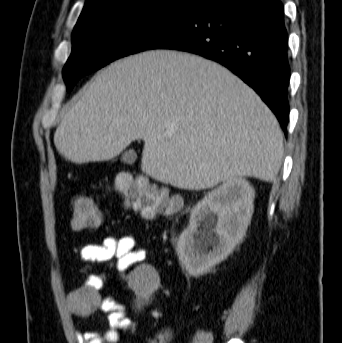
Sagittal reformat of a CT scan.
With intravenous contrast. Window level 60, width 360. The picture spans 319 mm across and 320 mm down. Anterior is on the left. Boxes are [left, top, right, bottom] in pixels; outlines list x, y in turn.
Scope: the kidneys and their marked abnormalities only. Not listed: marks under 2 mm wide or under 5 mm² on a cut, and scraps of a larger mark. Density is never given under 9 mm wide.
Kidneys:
Right kidney tissue: [175, 176, 256, 279].
No abnormality is recorded in the right kidney on this cut.